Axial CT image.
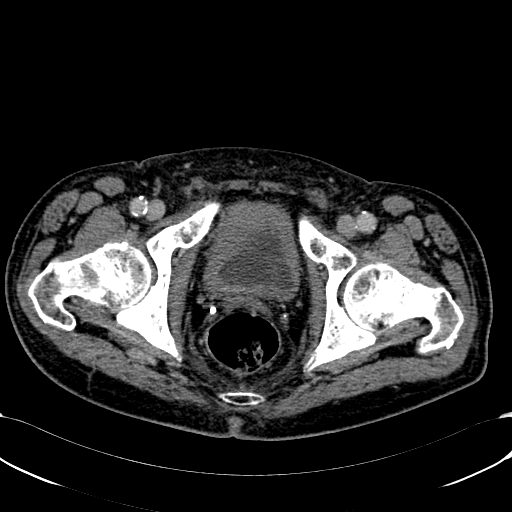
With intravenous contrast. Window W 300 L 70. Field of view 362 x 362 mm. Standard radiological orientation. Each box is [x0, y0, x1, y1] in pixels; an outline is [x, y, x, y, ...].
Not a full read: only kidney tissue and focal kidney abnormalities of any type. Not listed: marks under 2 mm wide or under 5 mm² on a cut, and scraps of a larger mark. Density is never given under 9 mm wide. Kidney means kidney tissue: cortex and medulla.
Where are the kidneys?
No kidney is on this slice, which lies roughly 17 cm below the level of the kidneys.
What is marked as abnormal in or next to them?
None.